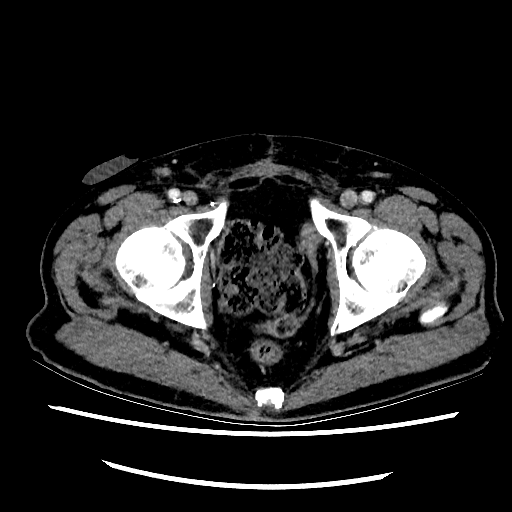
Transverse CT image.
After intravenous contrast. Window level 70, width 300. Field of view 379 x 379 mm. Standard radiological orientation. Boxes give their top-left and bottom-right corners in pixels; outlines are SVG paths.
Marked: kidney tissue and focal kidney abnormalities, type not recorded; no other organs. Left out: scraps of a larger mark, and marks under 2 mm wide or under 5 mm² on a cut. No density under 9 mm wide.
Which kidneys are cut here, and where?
This slice is about 18 cm below the level of the kidneys and shows no kidney.
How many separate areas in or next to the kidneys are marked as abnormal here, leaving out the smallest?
None.